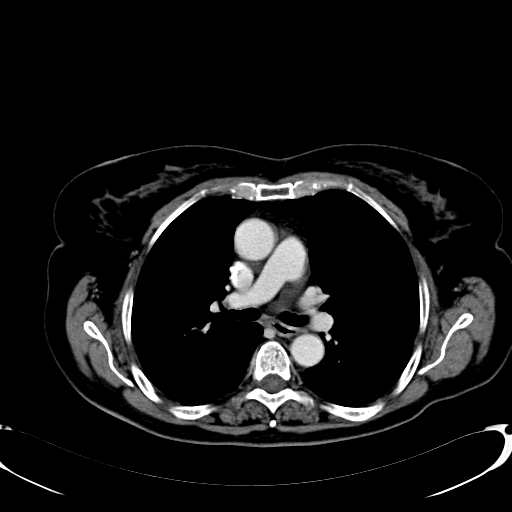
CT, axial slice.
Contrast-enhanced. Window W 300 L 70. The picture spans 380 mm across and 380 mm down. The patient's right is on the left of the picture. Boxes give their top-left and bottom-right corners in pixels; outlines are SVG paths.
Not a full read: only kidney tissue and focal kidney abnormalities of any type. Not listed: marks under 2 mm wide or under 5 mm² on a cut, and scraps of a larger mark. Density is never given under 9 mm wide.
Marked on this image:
The slice lies above the level of the kidneys, by about 15 cm; no kidney tissue is cut.